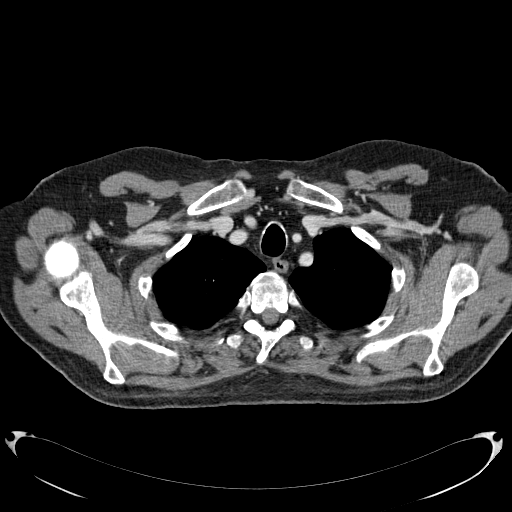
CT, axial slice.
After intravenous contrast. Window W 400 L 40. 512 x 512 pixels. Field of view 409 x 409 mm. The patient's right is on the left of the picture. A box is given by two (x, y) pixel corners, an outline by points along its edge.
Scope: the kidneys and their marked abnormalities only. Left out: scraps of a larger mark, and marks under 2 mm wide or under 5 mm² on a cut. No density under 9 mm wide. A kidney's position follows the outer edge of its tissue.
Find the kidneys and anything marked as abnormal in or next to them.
No kidney is on this slice, which lies about 22 cm above the level of the kidneys.